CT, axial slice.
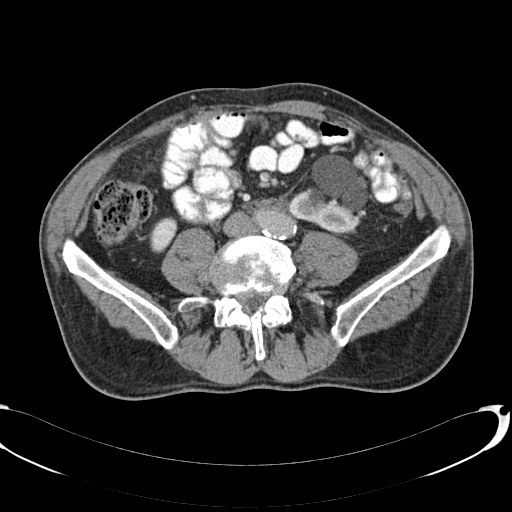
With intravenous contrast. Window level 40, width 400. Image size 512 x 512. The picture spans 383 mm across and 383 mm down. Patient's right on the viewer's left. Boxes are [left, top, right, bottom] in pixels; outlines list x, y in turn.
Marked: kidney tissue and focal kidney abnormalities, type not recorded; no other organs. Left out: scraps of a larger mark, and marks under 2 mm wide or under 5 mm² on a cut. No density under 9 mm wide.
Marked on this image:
Right kidney tissue: outline [164, 218, 175, 219, 176, 221, 175, 235, 172, 238, 171, 242, 168, 244, 166, 249, 162, 253, 155, 253, 151, 249, 151, 242, 150, 241, 151, 231, 154, 228, 156, 223, 160, 219]; the slice crosses its lower pole. Left kidney tissue: outline [302, 193, 309, 193, 311, 199, 315, 199, 313, 201, 314, 201, 333, 203, 337, 206, 345, 206, 345, 209, 351, 210, 352, 213, 358, 218, 357, 227, 351, 232, 347, 233, 328, 232, 314, 225, 309, 224, 309, 222, 296, 219, 288, 212, 288, 205, 293, 197].
No lesion is recorded in the right kidney on this cut.